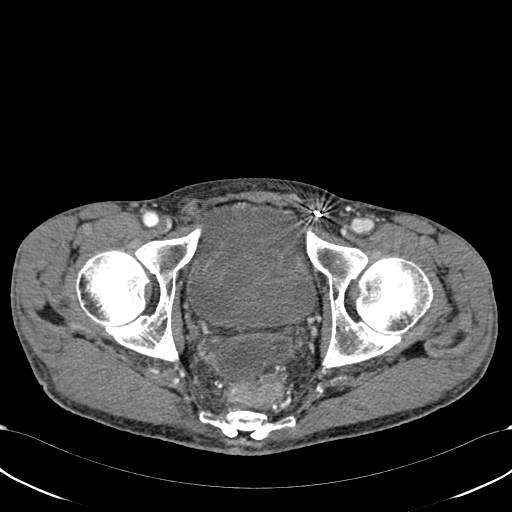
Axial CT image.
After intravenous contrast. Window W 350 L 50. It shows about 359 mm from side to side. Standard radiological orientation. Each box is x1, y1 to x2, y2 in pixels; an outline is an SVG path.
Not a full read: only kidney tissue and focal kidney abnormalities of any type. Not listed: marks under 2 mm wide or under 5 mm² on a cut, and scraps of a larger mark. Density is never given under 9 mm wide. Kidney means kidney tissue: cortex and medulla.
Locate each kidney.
No kidney is on this slice, which lies roughly 15 cm below the level of the kidney.
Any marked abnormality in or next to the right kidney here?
No.
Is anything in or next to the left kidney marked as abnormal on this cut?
No.